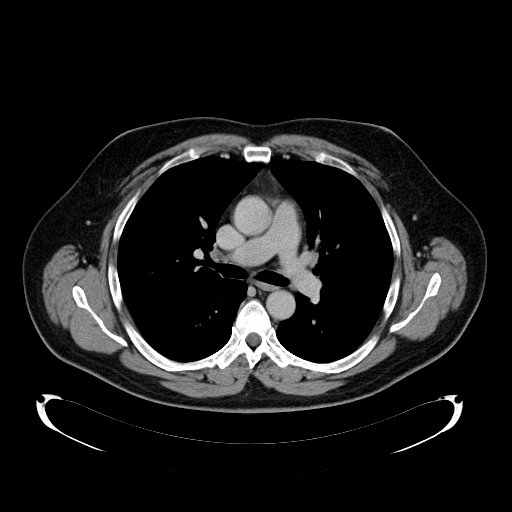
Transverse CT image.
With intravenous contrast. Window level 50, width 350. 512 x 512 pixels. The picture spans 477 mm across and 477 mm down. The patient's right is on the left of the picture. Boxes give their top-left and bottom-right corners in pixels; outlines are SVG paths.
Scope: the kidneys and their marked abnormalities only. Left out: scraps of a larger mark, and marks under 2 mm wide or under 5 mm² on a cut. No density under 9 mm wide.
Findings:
This slice is about 16 cm above the level of the kidneys and shows no kidney.